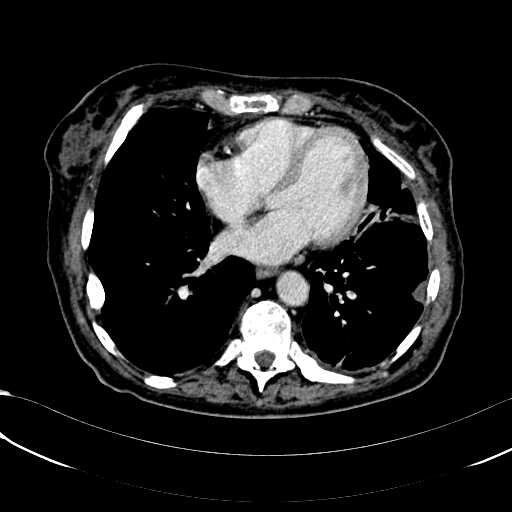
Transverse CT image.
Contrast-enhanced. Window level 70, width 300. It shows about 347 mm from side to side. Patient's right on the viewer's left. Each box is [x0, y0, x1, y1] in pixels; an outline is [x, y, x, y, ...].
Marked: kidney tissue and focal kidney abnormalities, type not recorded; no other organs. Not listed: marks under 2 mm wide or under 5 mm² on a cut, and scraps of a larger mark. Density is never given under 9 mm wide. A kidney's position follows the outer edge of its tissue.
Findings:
The slice lies above the level of the kidneys, by about 7 cm; no kidney tissue is cut.